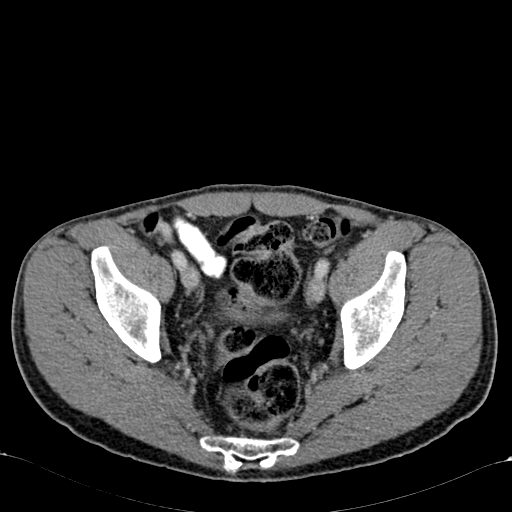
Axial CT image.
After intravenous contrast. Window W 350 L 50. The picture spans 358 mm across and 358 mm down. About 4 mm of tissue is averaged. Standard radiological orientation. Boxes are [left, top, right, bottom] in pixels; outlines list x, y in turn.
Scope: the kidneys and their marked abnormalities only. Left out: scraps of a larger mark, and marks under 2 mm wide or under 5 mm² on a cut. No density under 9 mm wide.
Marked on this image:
The slice lies below the level of the kidney, by roughly 13 cm; no kidney tissue is cut.